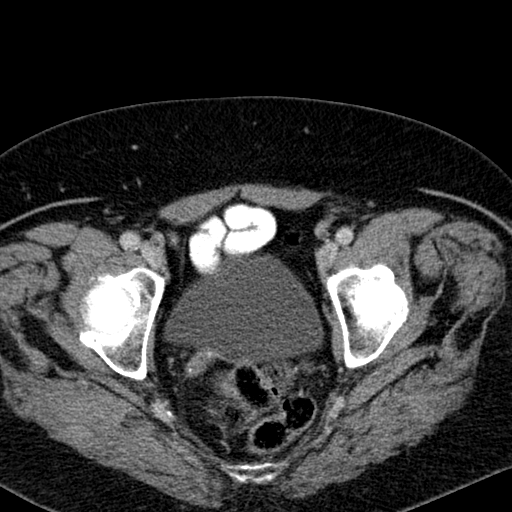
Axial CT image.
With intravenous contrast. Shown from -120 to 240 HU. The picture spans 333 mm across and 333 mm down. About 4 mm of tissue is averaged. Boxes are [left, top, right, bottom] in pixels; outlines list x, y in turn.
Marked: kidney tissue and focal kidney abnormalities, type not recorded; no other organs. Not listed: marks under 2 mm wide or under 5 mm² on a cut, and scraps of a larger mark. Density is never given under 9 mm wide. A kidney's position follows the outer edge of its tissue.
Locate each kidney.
The slice lies below the level of the kidneys, by roughly 14 cm; no kidney tissue is cut.
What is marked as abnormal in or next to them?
None.